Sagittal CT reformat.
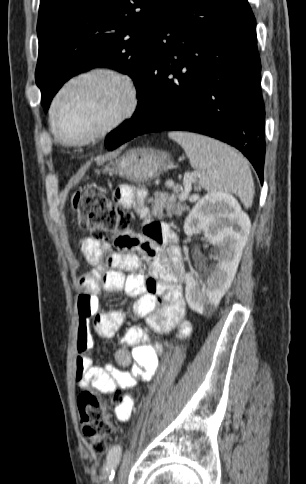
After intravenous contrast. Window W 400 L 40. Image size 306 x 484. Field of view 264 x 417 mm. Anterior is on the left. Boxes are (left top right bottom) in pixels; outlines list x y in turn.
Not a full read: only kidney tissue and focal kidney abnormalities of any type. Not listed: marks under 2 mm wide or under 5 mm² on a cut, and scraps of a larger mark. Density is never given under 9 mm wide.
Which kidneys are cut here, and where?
Left kidney tissue: outline (208 192 229 193 232 195 241 208 249 216 250 230 247 244 242 254 241 261 233 280 232 286 224 295 217 306 212 303 206 303 204 305 203 312 199 314 194 310 191 310 185 300 185 272 193 272 194 276 197 277 197 280 200 282 204 280 209 273 216 267 218 250 215 246 205 239 202 233 196 233 192 237 189 237 184 233 184 223 191 209 194 207 198 200).
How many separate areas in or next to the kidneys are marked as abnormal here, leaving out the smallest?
Two.
- Abnormality of the left kidney, at (201 302 219 320); seen only at its margin on this cut.
- The left kidney has an abnormality of 9 mm, posterior part, at (231 222 243 233).